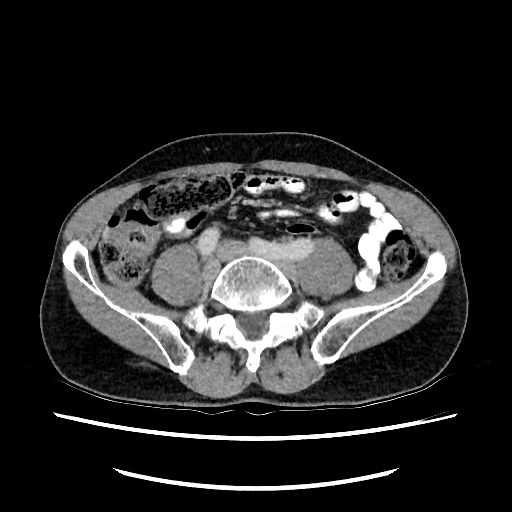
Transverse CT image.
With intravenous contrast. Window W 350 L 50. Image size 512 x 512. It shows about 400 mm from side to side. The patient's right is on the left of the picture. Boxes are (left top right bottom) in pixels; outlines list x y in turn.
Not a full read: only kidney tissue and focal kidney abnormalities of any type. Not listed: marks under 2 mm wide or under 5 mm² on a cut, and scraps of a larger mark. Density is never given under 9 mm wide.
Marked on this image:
No kidney is on this slice, which lies roughly 6 cm below the level of the kidneys.